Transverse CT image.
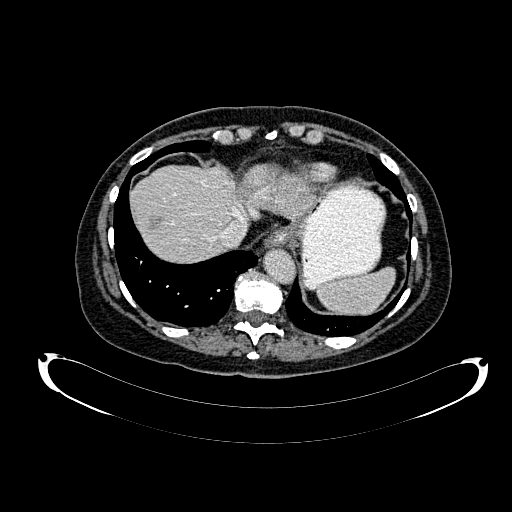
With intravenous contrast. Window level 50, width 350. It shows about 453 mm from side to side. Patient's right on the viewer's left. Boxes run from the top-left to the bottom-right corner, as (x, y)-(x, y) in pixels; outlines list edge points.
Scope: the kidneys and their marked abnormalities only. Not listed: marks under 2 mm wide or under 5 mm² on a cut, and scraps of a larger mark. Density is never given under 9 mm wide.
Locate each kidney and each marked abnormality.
The slice lies above the level of the kidneys, by roughly 5 cm; no kidney tissue is cut.